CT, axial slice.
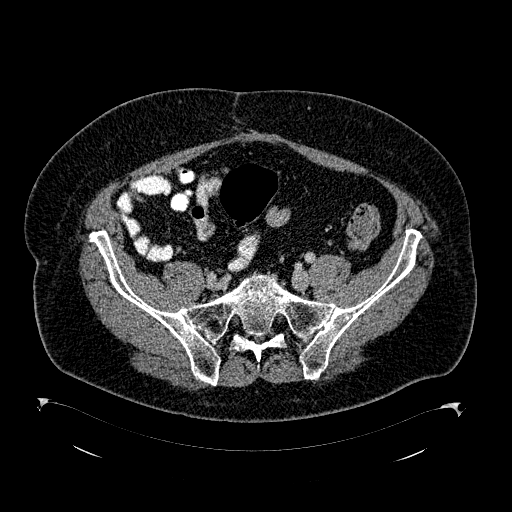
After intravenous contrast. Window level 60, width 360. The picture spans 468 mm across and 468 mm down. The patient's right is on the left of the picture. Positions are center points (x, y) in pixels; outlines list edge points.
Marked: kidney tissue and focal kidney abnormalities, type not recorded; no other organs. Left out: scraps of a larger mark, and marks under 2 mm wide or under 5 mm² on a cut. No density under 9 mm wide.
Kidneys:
No kidney is on this slice, which lies about 11 cm below the level of the kidneys.